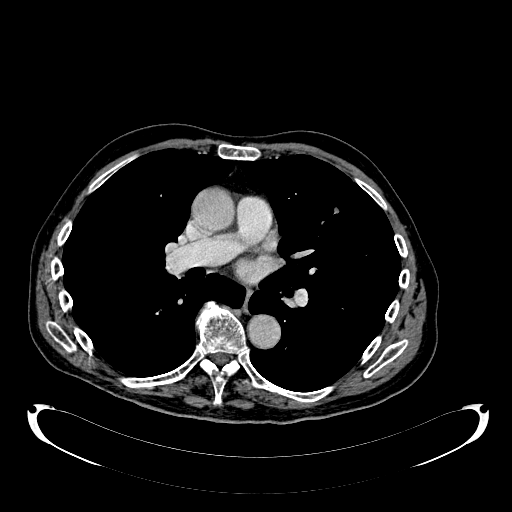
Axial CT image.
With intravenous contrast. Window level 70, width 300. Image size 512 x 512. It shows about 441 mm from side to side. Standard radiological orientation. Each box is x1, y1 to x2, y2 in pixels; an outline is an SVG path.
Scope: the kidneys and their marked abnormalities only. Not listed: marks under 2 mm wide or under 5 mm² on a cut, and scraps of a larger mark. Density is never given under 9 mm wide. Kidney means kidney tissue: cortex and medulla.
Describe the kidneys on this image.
The slice lies above the level of the kidneys, by about 12 cm; no kidney tissue is cut.